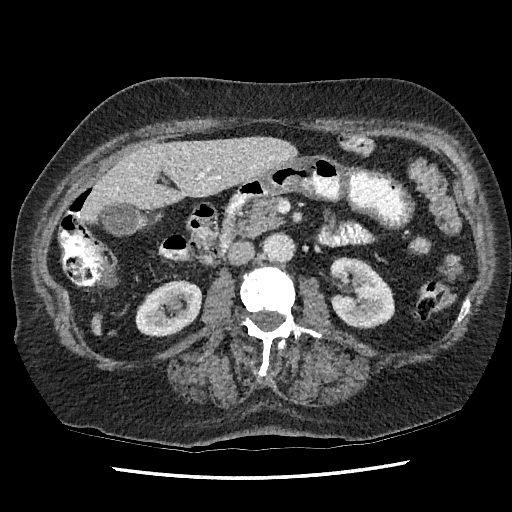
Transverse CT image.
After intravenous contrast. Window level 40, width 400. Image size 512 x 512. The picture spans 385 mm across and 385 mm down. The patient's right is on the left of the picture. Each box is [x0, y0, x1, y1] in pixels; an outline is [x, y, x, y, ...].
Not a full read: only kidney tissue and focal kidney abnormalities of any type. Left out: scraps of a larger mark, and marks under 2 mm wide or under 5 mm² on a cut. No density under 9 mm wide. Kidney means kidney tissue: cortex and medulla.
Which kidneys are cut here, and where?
Right kidney tissue: [135, 279, 204, 339], cut through its lower pole. The left renal parenchyma is at [329, 256, 397, 330], cut through its interpolar region.
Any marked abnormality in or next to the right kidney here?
No. No focal abnormality is marked in the right kidney on this image.
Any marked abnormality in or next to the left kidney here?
No. No focal abnormality is marked in the left kidney on this image.